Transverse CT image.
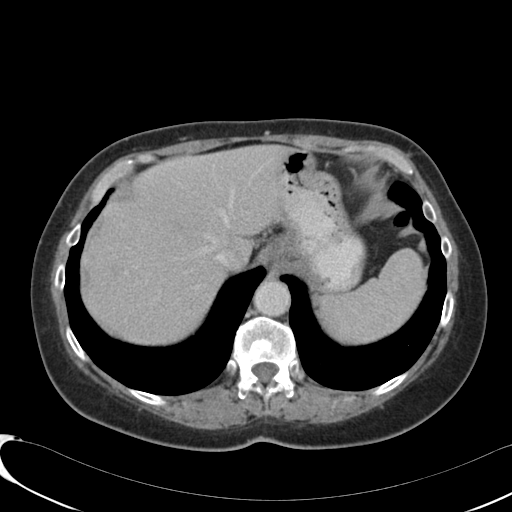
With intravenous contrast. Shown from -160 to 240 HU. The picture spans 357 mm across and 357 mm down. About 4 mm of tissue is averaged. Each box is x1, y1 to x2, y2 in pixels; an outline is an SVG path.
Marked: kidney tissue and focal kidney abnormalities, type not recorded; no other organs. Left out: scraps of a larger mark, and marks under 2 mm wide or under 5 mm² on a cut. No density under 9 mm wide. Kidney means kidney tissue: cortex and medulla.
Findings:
The slice lies above the level of the kidneys, by about 3 cm; no kidney tissue is cut.